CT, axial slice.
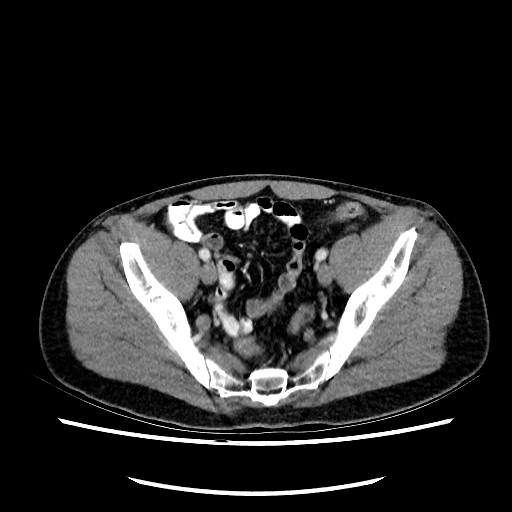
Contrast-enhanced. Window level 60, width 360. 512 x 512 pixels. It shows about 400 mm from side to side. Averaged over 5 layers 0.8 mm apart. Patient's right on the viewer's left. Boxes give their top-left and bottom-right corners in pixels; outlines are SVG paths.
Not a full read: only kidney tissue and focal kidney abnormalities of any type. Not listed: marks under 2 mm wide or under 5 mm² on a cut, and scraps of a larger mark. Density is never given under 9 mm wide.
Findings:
The slice lies below the level of the kidneys, by about 12 cm; no kidney tissue is cut.